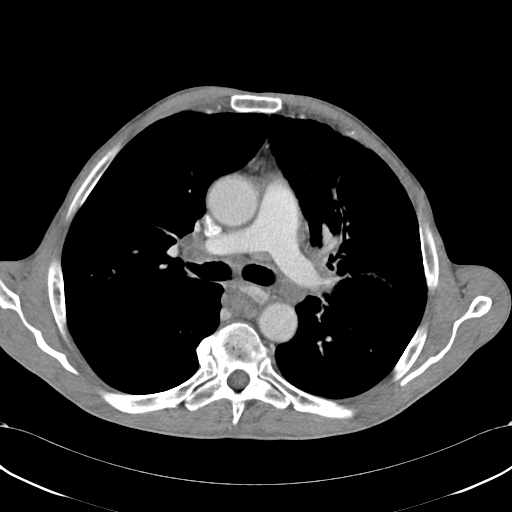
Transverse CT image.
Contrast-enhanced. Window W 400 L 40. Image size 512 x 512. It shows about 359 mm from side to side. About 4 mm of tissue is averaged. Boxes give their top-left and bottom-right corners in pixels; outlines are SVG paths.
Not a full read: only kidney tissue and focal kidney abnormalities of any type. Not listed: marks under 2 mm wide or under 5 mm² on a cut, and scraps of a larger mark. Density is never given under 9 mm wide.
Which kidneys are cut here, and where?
The slice lies above the level of the kidney, by roughly 20 cm; no kidney tissue is cut.
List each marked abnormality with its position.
None.